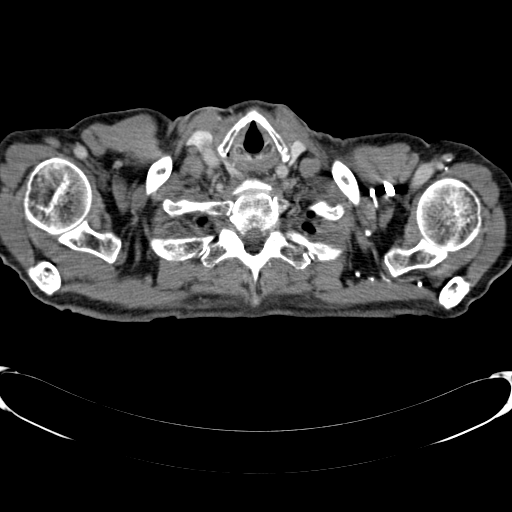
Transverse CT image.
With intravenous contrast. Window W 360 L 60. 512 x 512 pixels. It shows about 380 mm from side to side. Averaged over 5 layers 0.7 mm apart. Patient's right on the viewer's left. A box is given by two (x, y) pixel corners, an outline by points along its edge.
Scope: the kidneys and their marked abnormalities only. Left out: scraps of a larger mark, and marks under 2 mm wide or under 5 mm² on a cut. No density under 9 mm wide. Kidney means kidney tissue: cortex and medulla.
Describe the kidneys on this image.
This slice is roughly 27 cm above the level of the kidneys and shows no kidney.